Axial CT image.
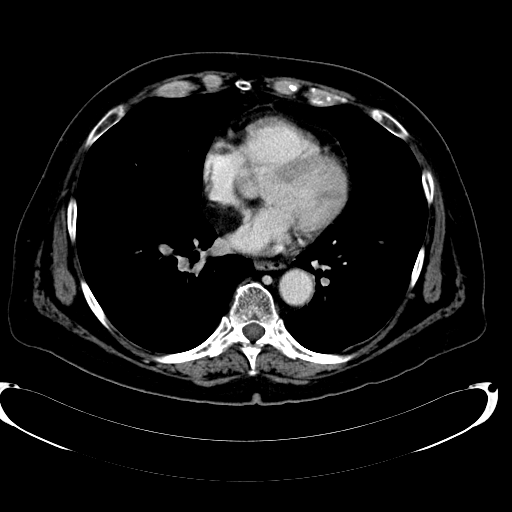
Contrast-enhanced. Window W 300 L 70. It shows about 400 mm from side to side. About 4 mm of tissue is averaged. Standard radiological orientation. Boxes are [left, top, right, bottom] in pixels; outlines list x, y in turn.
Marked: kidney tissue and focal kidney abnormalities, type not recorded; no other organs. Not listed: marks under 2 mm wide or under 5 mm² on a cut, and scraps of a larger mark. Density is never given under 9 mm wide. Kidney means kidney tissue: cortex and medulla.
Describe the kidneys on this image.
The slice lies above the level of the kidneys, by roughly 11 cm; no kidney tissue is cut.